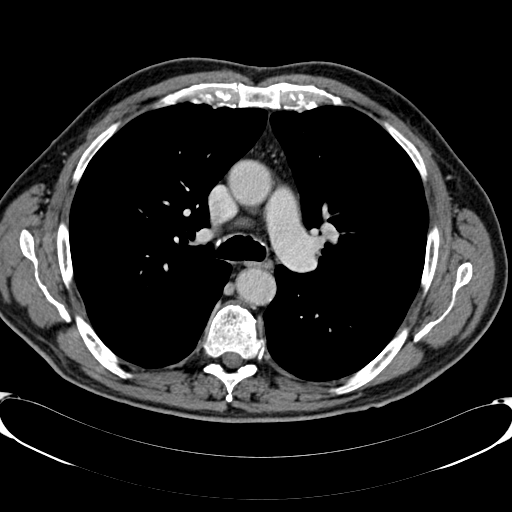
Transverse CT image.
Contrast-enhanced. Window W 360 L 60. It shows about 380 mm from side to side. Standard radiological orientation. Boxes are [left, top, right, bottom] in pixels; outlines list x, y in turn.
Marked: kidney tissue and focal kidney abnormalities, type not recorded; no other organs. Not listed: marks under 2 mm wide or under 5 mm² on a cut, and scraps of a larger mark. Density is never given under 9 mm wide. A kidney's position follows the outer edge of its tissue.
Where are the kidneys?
This slice is roughly 17 cm above the level of the kidneys and shows no kidney.
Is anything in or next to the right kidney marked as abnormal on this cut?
No.
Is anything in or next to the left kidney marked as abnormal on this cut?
No.